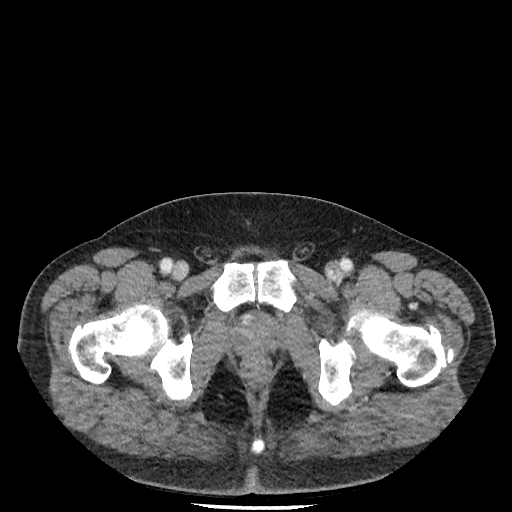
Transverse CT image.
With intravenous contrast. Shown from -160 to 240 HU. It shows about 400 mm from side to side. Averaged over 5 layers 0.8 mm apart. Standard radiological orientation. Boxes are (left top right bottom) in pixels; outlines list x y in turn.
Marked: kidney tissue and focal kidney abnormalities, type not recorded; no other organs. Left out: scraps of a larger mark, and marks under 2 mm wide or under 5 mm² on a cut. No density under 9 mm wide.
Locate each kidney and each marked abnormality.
The slice lies below the level of the kidney, by roughly 18 cm; no kidney tissue is cut.